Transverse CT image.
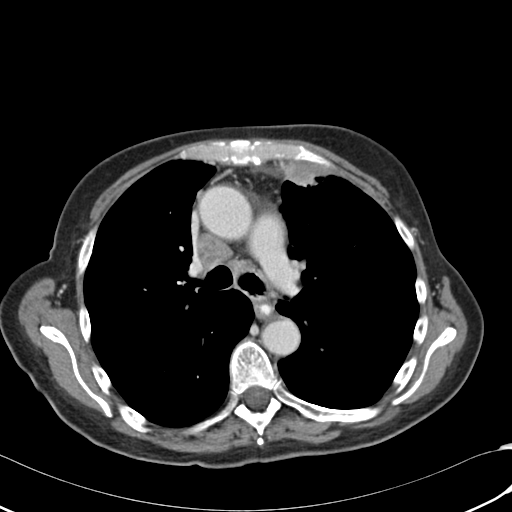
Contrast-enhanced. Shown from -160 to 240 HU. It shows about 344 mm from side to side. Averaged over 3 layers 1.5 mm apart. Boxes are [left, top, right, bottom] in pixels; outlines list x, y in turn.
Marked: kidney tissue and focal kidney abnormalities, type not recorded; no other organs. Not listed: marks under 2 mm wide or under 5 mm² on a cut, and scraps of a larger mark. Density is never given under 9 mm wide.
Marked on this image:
No kidney is on this slice, which lies about 15 cm above the level of the kidneys.